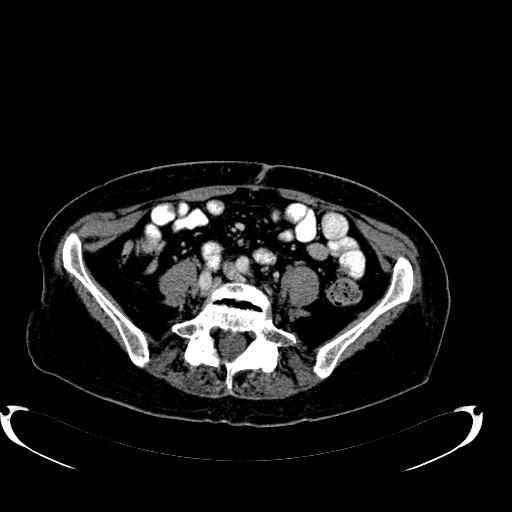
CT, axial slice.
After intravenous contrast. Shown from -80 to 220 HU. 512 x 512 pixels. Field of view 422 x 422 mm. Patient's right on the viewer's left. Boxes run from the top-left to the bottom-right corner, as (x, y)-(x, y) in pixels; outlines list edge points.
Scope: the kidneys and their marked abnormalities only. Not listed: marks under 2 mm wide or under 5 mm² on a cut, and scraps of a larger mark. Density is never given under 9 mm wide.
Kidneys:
This slice is about 5 cm below the level of the kidneys and shows no kidney.